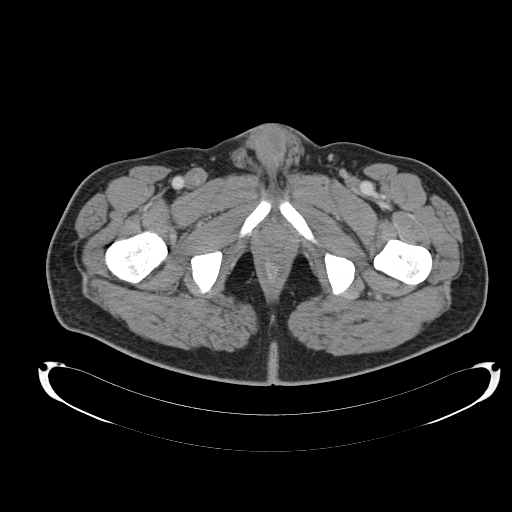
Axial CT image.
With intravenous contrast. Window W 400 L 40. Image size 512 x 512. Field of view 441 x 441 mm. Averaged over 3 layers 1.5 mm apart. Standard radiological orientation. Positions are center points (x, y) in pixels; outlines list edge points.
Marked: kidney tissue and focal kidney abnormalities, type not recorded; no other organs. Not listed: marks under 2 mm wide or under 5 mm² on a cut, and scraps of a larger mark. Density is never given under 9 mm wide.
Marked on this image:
This slice is about 21 cm below the level of the kidneys and shows no kidney.